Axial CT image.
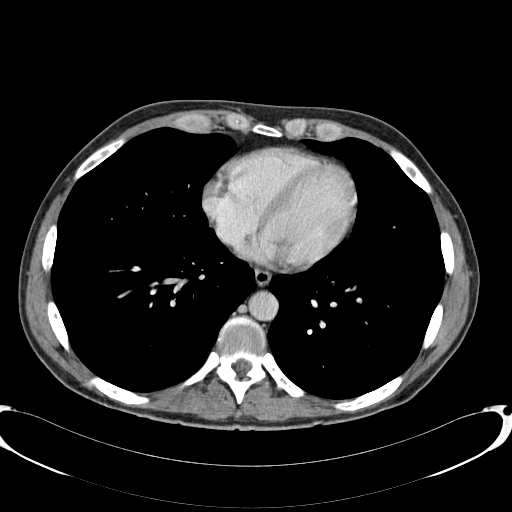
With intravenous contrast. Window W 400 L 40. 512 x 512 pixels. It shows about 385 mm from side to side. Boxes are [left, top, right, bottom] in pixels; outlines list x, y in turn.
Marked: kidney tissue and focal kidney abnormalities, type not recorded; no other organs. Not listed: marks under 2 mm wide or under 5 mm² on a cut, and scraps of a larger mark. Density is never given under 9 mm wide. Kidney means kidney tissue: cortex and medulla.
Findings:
The slice lies above the level of the kidneys, by about 10 cm; no kidney tissue is cut.